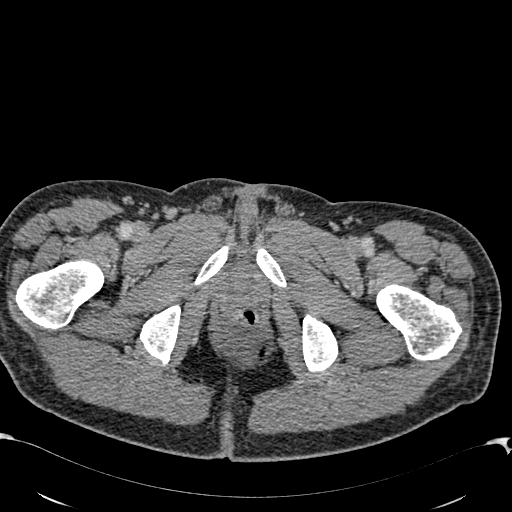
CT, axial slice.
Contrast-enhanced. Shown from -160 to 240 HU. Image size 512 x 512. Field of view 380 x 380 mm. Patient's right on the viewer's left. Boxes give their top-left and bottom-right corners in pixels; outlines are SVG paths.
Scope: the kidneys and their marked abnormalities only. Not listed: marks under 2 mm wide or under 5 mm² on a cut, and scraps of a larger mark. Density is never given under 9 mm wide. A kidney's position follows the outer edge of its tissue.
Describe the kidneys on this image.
This slice is roughly 14 cm below the level of the kidneys and shows no kidney.